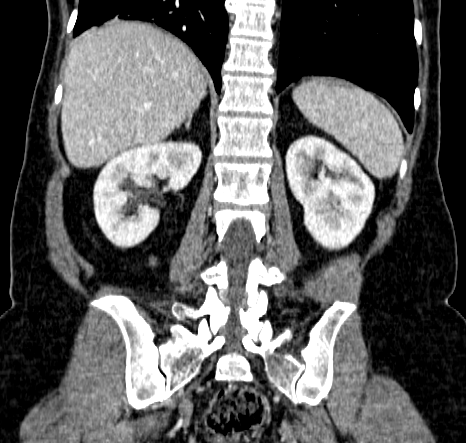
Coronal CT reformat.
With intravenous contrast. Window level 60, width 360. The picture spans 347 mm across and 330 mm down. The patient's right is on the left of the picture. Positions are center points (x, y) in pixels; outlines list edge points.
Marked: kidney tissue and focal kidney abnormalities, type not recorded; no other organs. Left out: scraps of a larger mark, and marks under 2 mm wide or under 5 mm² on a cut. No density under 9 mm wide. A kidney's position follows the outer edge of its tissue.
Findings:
Right kidney tissue: outline (148, 143) (193, 143) (202, 153) (201, 163) (196, 173) (189, 181) (189, 183) (178, 191) (174, 191) (170, 187) (169, 179) (167, 177) (162, 177) (157, 173) (155, 175) (151, 175) (146, 179) (132, 179) (124, 187) (123, 190) (129, 194) (126, 203) (126, 209) (124, 211) (128, 214) (132, 216) (138, 211) (139, 206) (147, 206) (149, 208) (157, 210) (158, 222) (154, 230) (150, 233) (150, 235) (140, 244) (132, 248) (120, 248) (113, 244) (107, 238) (96, 219) (96, 213) (94, 210) (94, 187) (99, 178) (99, 175) (112, 159) (124, 151) (129, 151) (136, 147) (142, 147). Left kidney tissue: outline (306, 135) (316, 135) (332, 143) (340, 151) (344, 151) (361, 167) (365, 174) (369, 177) (375, 188) (373, 208) (364, 227) (352, 241) (352, 243) (344, 248) (327, 248) (320, 244) (311, 235) (309, 229) (306, 227) (305, 224) (305, 209) (303, 205) (295, 198) (294, 193) (288, 183) (285, 162) (287, 151) (297, 139) (300, 139).
No focal abnormality is recorded in either kidney on this cut.